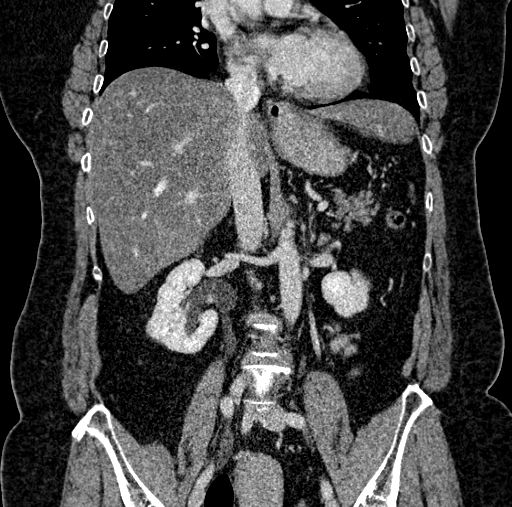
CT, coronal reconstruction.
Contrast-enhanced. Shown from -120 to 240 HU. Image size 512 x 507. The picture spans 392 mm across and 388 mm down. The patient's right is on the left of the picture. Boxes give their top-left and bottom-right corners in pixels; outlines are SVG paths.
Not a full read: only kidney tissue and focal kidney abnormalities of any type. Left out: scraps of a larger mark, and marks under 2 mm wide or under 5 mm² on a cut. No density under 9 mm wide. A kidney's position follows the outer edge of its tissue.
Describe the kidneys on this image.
Right kidney x1=144 y1=258 x2=220 y2=356. Left kidney tissue: x1=320 y1=268 x2=371 y2=317.
No focal abnormality is marked in either kidney on this image.